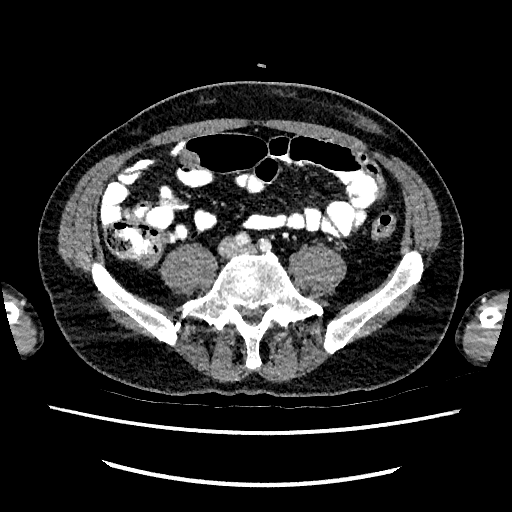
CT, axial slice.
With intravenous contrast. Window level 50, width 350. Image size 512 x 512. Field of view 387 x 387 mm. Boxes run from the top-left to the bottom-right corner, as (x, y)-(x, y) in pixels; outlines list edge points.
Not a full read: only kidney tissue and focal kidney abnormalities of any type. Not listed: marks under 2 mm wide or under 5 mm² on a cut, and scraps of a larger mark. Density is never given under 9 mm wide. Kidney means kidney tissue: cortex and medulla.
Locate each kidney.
No kidney is on this slice, which lies roughly 5 cm below the level of the kidney.
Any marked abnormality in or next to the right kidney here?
No.
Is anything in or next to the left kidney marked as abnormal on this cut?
No.